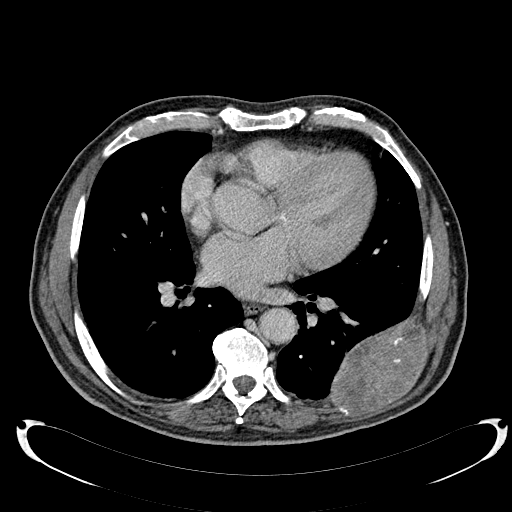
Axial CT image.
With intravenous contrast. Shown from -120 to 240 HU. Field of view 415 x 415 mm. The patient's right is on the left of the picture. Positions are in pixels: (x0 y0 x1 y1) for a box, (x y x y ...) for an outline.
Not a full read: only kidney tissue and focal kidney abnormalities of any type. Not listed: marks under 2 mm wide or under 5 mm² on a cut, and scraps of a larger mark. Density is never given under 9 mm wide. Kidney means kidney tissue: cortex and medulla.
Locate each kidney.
The slice lies above the level of the kidneys, by roughly 15 cm; no kidney tissue is cut.
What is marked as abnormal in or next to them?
None.